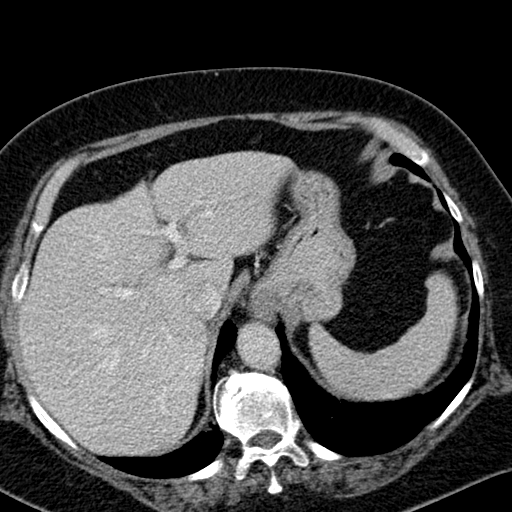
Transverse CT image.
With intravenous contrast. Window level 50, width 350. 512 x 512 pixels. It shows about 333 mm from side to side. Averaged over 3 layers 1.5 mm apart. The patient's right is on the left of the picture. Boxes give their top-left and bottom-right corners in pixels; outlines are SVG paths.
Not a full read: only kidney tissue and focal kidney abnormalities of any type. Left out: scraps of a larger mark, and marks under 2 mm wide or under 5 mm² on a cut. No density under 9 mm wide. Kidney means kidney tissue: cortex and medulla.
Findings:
No kidney is on this slice, which lies roughly 3 cm above the level of the kidneys.